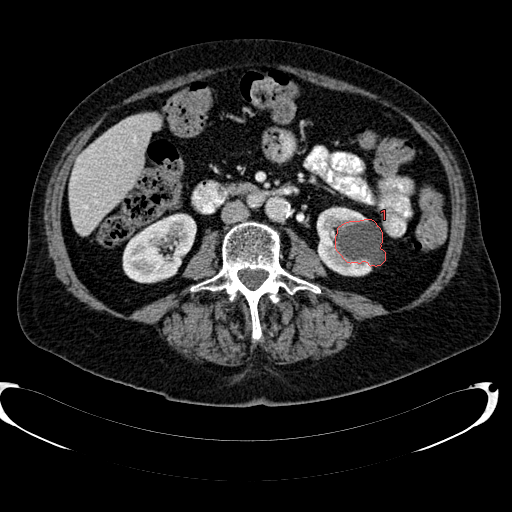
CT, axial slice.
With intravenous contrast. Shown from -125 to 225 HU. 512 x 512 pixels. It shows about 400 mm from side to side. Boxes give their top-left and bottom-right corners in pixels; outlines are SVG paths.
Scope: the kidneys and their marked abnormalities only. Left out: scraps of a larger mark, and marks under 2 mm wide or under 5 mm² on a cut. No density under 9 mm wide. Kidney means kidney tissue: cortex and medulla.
Right kidney tissue: outline M174 214H187L191 216L195 220L197 227L196 237L193 240L192 246L186 254V256L182 258V262L180 263L177 273L168 279L161 280L160 282L156 283H140L136 280L129 278V276L125 273L123 265V255L125 247L128 245L129 241L137 234H139L146 228L150 227L157 221L168 218L169 216H172Z. Left kidney tissue: outline M333 207H344L361 214L367 220L360 223L347 224L340 228L339 230H331H335L334 232L337 236L338 250L348 261L360 262L362 260H366L371 265L379 264L378 267L373 268L369 274L364 276H344L330 269L321 260L319 256L320 237L317 232V220L325 210L331 209Z.
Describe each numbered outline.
1. The left kidney has a focal abnormality of 4.3 x 3.6 cm, lateral part, about 10 HU inside, close to water in density.